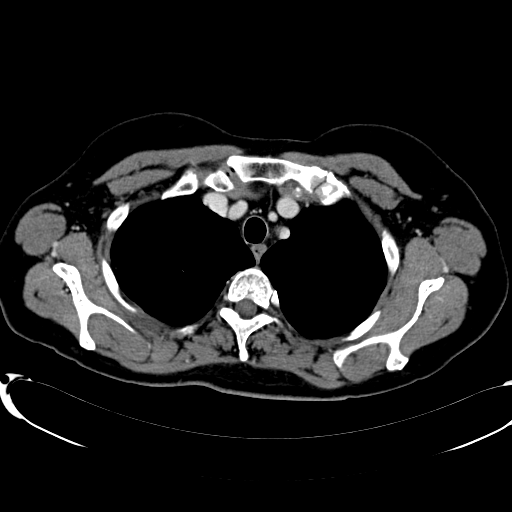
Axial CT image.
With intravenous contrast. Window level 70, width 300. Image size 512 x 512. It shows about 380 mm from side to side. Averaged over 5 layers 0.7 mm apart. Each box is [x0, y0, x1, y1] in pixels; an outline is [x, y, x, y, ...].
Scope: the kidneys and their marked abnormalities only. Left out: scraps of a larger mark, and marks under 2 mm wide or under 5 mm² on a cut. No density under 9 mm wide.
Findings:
This slice is about 25 cm above the level of the kidneys and shows no kidney.